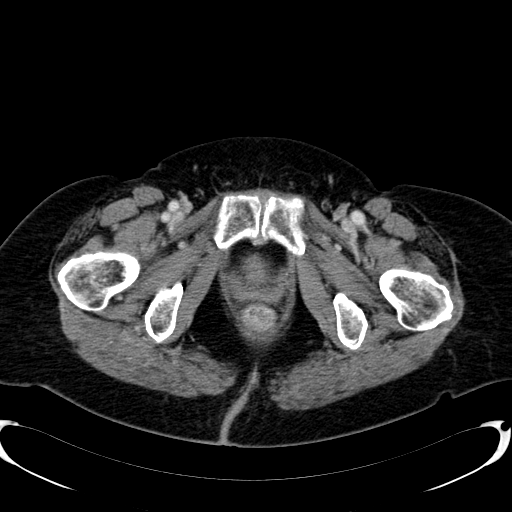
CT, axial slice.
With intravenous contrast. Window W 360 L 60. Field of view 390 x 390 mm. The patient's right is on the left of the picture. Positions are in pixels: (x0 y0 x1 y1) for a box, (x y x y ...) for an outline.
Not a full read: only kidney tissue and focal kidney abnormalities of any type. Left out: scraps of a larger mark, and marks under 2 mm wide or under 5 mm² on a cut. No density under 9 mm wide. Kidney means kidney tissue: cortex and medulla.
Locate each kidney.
No kidney is on this slice, which lies about 19 cm below the level of the kidney.
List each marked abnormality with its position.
None.